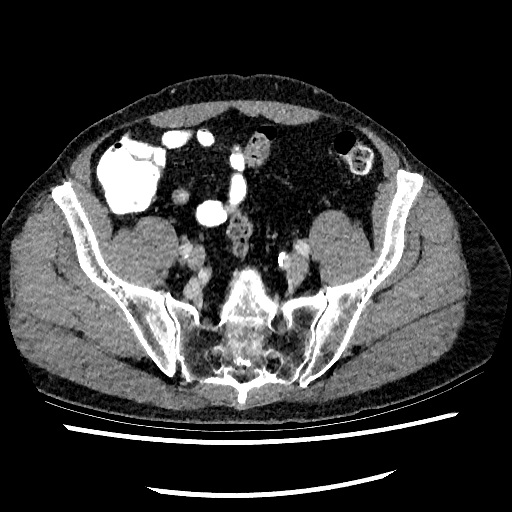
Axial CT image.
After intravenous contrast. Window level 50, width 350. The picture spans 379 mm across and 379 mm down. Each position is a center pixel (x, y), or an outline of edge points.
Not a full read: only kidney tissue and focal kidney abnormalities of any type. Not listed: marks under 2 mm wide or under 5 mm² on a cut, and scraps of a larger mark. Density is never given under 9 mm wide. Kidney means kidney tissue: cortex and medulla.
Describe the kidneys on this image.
No kidney is on this slice, which lies about 11 cm below the level of the kidneys.